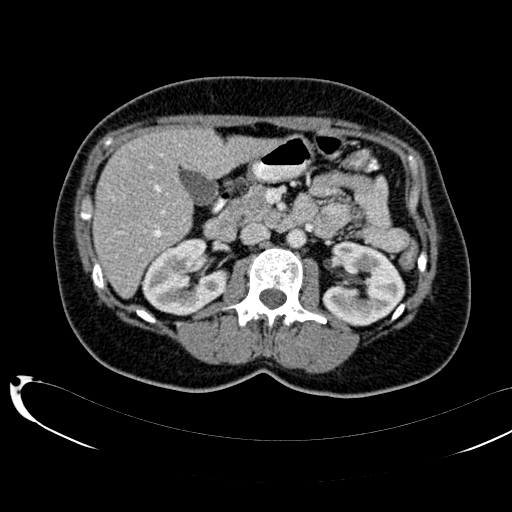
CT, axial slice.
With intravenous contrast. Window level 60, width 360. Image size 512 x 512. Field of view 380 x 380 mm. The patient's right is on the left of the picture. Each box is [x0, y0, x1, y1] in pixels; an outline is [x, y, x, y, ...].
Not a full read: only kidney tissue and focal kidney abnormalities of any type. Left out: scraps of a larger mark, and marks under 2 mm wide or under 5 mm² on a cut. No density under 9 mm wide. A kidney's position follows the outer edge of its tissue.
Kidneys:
Right kidney [142, 238, 228, 317], cut through its mid portion. Left kidney [322, 240, 406, 327], at the level of its mid portion.
No focal abnormality is marked in either kidney on this image.